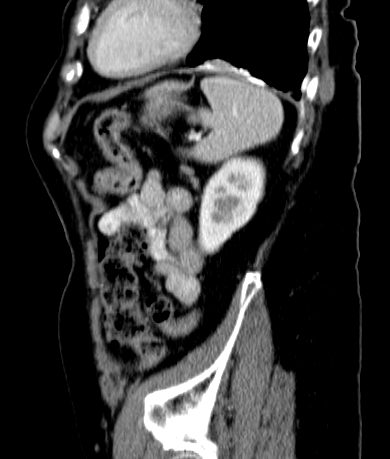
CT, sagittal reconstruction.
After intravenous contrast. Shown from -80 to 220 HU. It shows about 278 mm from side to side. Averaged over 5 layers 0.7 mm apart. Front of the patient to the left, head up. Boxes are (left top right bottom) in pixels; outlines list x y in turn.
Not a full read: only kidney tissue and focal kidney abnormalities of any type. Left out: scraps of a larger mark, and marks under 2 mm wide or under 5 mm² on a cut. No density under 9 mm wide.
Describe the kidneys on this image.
Left kidney tissue: (198 155 267 255).
No focal abnormality is marked in the left kidney on this image.